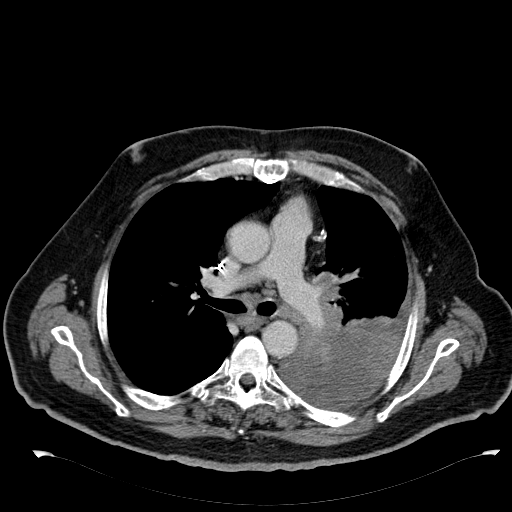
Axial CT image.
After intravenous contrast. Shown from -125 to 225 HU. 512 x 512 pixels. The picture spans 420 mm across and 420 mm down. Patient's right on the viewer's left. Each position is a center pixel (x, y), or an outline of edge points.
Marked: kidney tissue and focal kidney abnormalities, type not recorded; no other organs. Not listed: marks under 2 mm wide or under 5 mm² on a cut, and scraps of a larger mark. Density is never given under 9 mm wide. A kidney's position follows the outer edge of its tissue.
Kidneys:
This slice is roughly 18 cm above the level of the kidneys and shows no kidney.